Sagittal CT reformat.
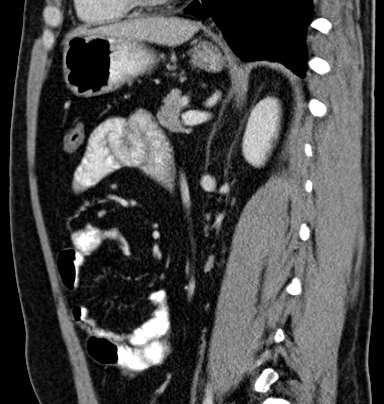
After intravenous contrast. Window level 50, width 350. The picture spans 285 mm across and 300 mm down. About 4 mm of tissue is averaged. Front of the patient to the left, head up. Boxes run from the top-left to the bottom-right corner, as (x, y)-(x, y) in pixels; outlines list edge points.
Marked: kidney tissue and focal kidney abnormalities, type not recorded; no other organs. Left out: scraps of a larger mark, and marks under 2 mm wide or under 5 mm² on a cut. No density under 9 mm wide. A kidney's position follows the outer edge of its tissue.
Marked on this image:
Left kidney tissue: outline (267, 98) (275, 98) (279, 101) (279, 132) (278, 136) (274, 137) (270, 142) (270, 143) (273, 146) (271, 152) (266, 157) (262, 165) (256, 166) (247, 160) (243, 152) (244, 137) (247, 132) (252, 112) (261, 101).
| Finding | Site and notes | Size | Density | Location |
|---|---|---|---|---|
| focal lesion, left kidney | posterior part | 5 by 5 mm | - | (269, 137)-(277, 146) |